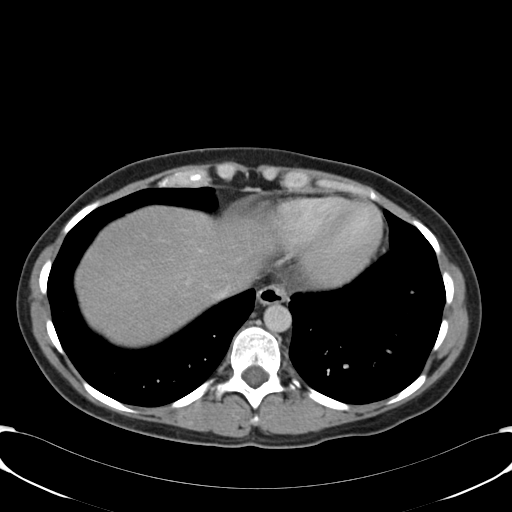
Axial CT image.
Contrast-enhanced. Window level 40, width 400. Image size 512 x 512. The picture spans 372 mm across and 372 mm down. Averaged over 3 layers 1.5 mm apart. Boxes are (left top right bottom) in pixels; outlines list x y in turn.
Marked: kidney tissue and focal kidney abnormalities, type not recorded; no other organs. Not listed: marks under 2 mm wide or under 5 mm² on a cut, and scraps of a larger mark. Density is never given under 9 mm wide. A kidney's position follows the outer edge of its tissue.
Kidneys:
The slice lies above the level of the kidneys, by about 3 cm; no kidney tissue is cut.